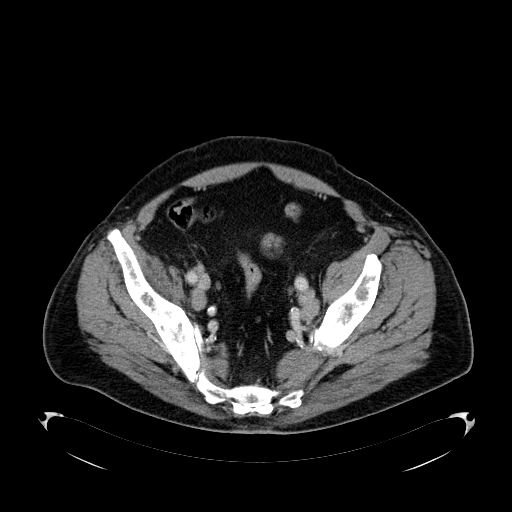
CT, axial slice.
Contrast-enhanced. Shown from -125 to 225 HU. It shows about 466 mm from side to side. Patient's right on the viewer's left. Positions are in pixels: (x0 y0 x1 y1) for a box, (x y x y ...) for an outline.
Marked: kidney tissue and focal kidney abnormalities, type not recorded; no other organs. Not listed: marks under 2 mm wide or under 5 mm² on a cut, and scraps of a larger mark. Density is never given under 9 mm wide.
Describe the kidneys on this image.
This slice is roughly 15 cm below the level of the kidneys and shows no kidney.